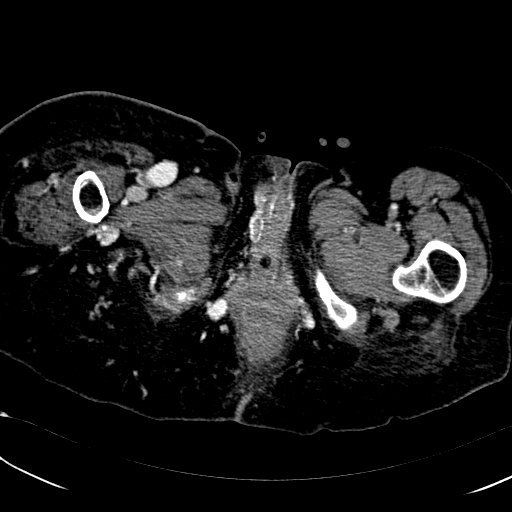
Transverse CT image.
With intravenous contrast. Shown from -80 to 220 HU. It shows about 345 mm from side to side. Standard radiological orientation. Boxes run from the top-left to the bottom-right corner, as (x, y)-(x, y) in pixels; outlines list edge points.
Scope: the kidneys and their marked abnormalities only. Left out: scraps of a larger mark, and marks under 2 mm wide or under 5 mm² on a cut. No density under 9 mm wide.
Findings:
This slice is about 24 cm below the level of the kidney and shows no kidney.